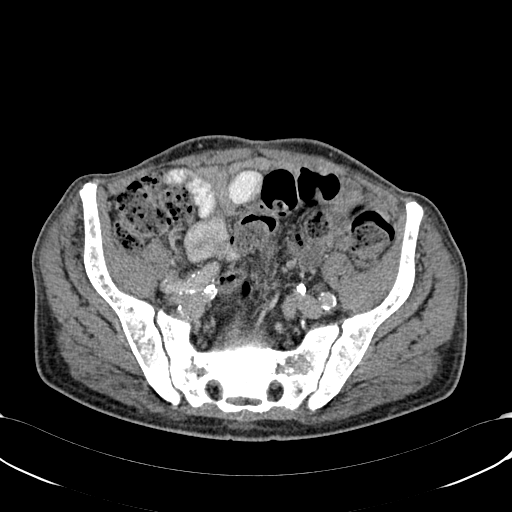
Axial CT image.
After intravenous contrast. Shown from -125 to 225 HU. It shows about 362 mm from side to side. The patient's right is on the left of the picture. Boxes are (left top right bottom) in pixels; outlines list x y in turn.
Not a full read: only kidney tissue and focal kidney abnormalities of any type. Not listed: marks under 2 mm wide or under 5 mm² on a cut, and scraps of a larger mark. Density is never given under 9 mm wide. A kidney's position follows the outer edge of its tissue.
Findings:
No kidney is on this slice, which lies roughly 8 cm below the level of the kidneys.